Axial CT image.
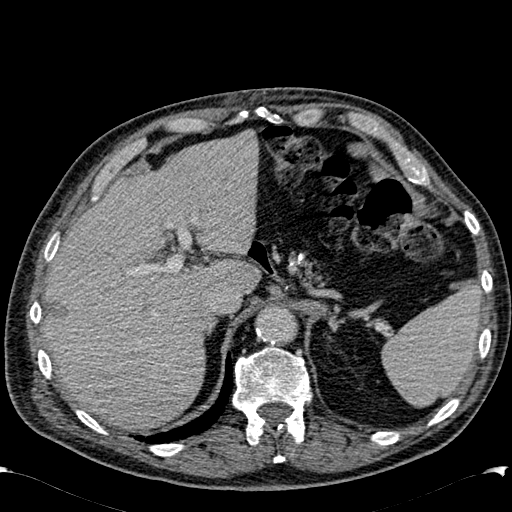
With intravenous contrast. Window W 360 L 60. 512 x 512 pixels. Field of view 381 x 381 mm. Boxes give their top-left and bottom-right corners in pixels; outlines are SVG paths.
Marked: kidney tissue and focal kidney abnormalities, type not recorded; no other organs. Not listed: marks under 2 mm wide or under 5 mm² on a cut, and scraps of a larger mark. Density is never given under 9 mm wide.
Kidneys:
No kidney is on this slice, which lies less than 3 cm above the level of the kidneys.